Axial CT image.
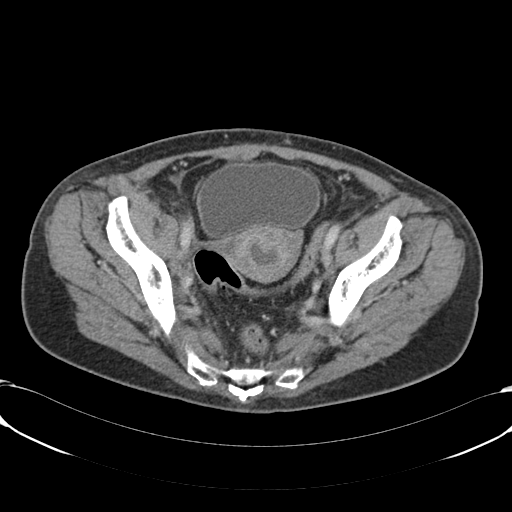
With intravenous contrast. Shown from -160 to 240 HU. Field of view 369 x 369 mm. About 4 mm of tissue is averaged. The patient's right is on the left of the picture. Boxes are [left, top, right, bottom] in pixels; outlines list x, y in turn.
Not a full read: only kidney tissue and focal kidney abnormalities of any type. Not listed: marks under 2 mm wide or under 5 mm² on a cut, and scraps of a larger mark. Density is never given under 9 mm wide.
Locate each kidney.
The slice lies below the level of the kidneys, by roughly 11 cm; no kidney tissue is cut.
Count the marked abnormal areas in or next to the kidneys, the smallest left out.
None.